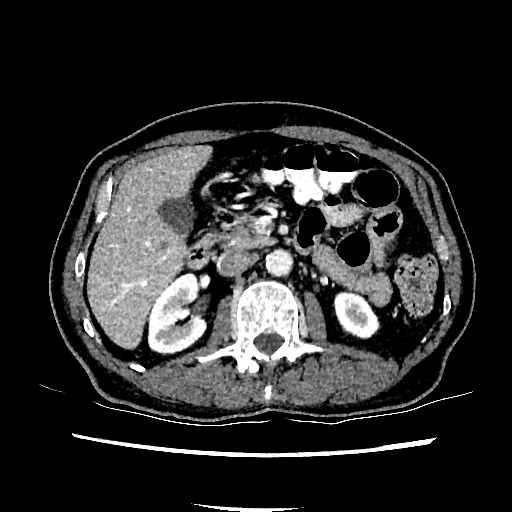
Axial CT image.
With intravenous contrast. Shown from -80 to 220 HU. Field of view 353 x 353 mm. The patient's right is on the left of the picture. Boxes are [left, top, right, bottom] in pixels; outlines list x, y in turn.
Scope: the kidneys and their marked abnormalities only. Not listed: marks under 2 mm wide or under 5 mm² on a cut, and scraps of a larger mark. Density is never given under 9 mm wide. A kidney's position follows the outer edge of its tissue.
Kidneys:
Right kidney [146, 272, 208, 356], at the level of its middle third. The left renal parenchyma is at [333, 291, 381, 340], cut through its lower third.
No focal abnormality is marked in either kidney on this image.